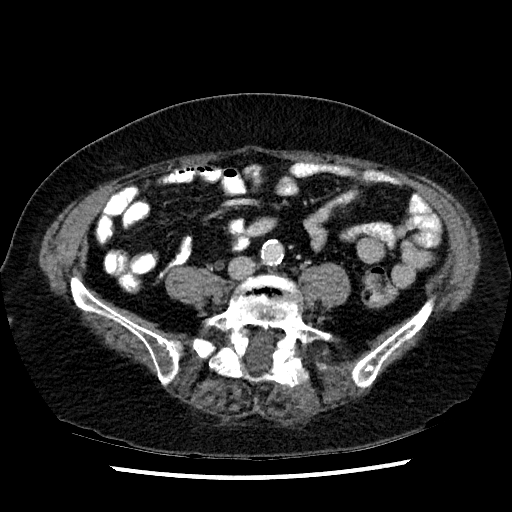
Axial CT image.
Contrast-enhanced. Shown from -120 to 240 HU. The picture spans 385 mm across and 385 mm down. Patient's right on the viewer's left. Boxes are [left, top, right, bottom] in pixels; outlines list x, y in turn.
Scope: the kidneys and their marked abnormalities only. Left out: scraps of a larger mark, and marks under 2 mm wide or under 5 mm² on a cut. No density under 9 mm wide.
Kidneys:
The slice lies below the level of the kidneys, by roughly 4 cm; no kidney tissue is cut.